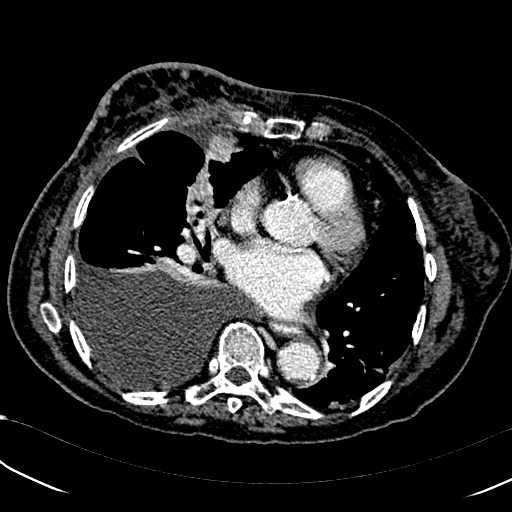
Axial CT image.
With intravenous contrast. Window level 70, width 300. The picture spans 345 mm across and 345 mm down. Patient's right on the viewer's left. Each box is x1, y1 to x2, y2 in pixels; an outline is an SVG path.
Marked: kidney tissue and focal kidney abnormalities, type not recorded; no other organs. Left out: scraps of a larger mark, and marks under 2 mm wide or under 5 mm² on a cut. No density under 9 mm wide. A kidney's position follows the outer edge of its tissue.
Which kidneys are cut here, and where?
This slice is about 9 cm above the level of the kidney and shows no kidney.
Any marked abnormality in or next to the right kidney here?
No.
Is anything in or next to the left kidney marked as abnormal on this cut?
No.